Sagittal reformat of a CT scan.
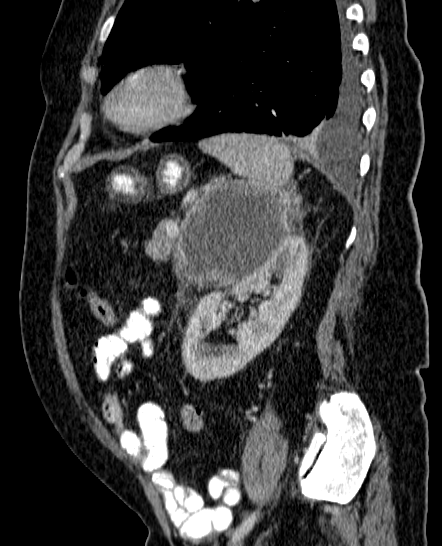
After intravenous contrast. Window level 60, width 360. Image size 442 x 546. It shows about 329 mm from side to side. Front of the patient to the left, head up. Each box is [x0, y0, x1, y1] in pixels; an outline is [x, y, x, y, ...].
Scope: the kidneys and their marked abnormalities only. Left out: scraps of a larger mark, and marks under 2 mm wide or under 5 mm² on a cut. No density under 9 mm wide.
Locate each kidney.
Left kidney tissue: outline [288, 236, 298, 236, 300, 238, 304, 238, 306, 240, 308, 248, 308, 268, 306, 276, 303, 279, 302, 292, 300, 294, 299, 302, 295, 310, 291, 313, 286, 324, 275, 341, 268, 347, 266, 347, 242, 369, 237, 371, 234, 375, 230, 375, 225, 379, 214, 379, 209, 383, 201, 383, 192, 375, 189, 374, 186, 370, 185, 364, 182, 359, 183, 337, 185, 335, 185, 331, 188, 327, 193, 312, 197, 309, 198, 303, 207, 294, 217, 292, 221, 295, 221, 300, 218, 304, 217, 311, 217, 313, 220, 315, 220, 326, 216, 330, 210, 331, 206, 334, 204, 338, 204, 342, 211, 351, 214, 351, 218, 355, 220, 353, 223, 353, 236, 342, 237, 329, 241, 323, 245, 323, 250, 318, 257, 317, 260, 305, 264, 299, 264, 296, 262, 294, 257, 294, 253, 290, 247, 290, 243, 294, 232, 294, 232, 288, 234, 286, 240, 286, 246, 278, 256, 272, 271, 257, 278, 246, 280, 240].
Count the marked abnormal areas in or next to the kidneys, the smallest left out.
One.
- Mass next to the left kidney, 106 by 72 mm, outline [230, 179, 244, 179, 246, 181, 255, 181, 269, 187, 282, 187, 295, 192, 300, 199, 295, 205, 289, 217, 289, 220, 280, 237, 274, 254, 257, 272, 242, 282, 233, 284, 231, 286, 198, 286, 196, 284, 192, 284, 190, 282, 183, 280, 182, 277, 178, 274, 176, 270, 176, 252, 180, 243, 186, 220, 190, 215, 198, 198, 213, 185, 222, 181, 228, 181]; more likely adrenal than renal; average density 30 HU, hypodense to the adjacent parenchyma (95 HU).